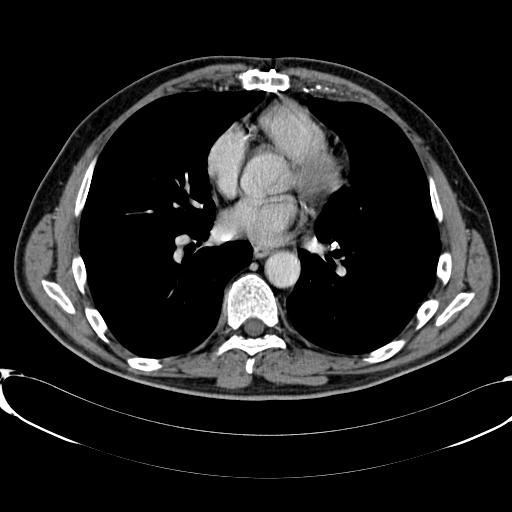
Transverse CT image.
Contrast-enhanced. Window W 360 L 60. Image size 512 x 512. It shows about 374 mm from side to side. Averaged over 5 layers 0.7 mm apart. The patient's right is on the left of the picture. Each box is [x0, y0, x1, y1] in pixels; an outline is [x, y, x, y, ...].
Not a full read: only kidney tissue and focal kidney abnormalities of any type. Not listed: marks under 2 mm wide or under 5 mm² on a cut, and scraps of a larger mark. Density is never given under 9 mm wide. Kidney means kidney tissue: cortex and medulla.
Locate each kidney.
The slice lies above the level of the kidneys, by roughly 11 cm; no kidney tissue is cut.
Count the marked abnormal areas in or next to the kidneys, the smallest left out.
None.